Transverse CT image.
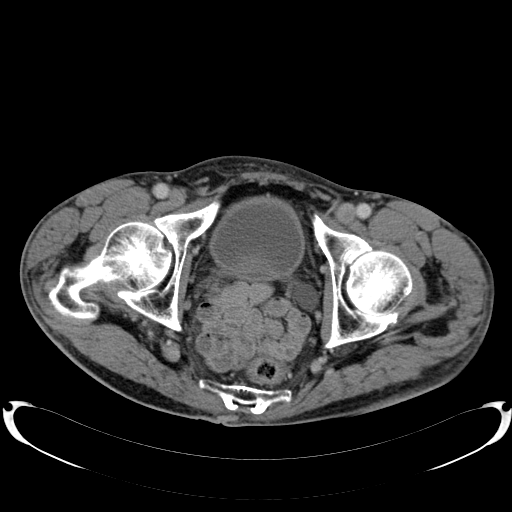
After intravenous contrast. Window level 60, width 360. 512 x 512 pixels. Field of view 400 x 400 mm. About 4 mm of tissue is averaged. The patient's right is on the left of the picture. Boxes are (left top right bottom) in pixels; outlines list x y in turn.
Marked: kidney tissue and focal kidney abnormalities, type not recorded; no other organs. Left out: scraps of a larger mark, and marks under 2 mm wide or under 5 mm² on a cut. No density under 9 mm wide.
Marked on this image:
No kidney is on this slice, which lies about 14 cm below the level of the kidneys.